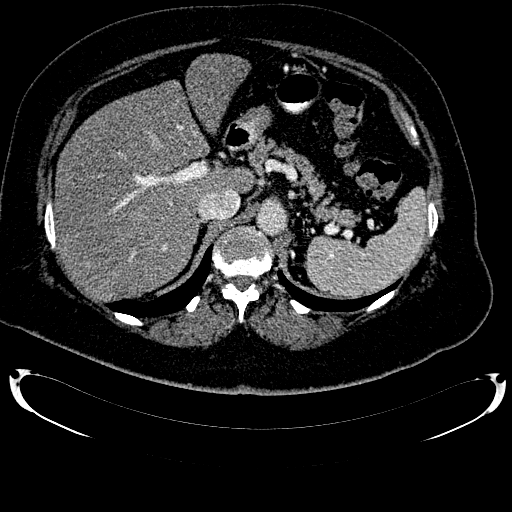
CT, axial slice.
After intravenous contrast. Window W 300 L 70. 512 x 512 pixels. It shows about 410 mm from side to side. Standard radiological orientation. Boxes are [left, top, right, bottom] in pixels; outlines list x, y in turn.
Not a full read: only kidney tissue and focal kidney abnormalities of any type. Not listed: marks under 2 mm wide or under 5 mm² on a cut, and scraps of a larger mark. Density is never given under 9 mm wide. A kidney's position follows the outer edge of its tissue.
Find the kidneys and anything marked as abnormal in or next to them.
This slice is roughly 3 cm above the level of the kidney and shows no kidney.